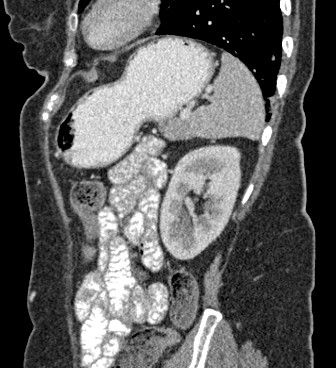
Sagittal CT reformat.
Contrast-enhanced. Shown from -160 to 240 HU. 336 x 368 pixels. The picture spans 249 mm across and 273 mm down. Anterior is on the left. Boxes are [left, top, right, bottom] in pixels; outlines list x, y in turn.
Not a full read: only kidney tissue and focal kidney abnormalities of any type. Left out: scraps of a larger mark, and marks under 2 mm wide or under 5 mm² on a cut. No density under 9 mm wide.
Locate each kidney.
Left kidney tissue: [158, 143, 243, 263].
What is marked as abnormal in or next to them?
No focal lesion is recorded in the left kidney on this cut.